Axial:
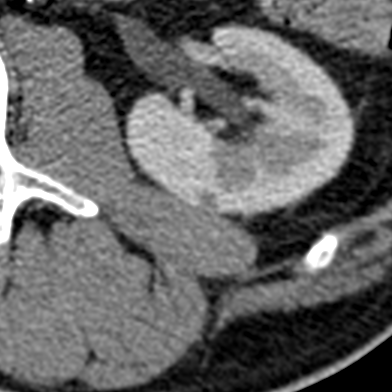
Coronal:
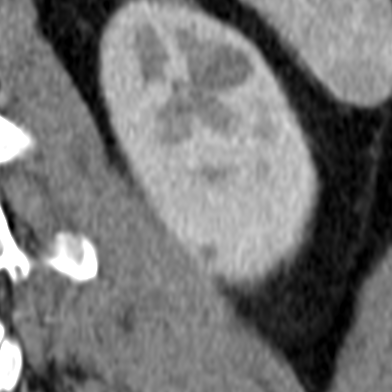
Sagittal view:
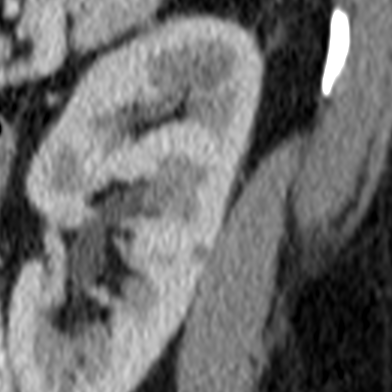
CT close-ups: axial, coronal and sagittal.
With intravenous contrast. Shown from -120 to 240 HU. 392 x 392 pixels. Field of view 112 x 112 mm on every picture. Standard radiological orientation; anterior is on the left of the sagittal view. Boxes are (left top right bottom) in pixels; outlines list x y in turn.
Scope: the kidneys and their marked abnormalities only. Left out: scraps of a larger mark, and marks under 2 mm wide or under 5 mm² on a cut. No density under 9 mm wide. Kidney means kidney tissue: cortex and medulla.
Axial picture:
Left kidney tissue: outline (226 24 245 24 249 30 260 30 292 43 297 51 307 55 315 63 319 64 324 72 328 73 329 77 340 88 344 101 349 103 352 109 356 135 349 159 344 161 343 165 327 184 318 187 309 196 303 196 297 205 291 205 288 208 276 208 273 211 258 211 255 214 222 214 217 209 212 193 201 193 199 195 199 207 193 207 183 202 179 196 163 189 155 181 150 181 136 162 133 150 127 146 127 113 133 109 139 100 152 93 163 94 171 102 187 109 192 117 199 118 214 133 214 139 219 142 231 142 243 138 251 127 261 126 265 122 262 113 252 107 268 104 268 95 262 83 246 73 233 72 232 68 223 62 220 53 215 51 211 44 211 32 221 30), cut through its middle third.
7 x 5 mm lesion of the left kidney, posteromedial part, at (197 191 219 215).
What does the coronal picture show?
Left kidney tissue: outline (124 0 187 0 203 8 222 19 232 28 240 31 261 52 277 83 286 93 287 100 300 129 310 145 317 173 317 200 307 241 288 264 281 269 275 270 263 280 256 281 249 286 228 286 216 280 203 264 203 261 216 257 215 250 211 246 208 246 200 252 198 260 191 258 169 236 125 164 107 114 100 83 100 41 103 30 108 20).
Lesion of the left kidney, medial part, 5 x 4 mm, at (198 243 219 262).
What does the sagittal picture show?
Left kidney tissue: outline (188 13 207 13 220 18 233 19 241 28 249 30 262 62 262 76 259 84 259 100 253 116 250 142 247 152 241 158 226 216 220 226 217 240 213 248 209 249 200 244 193 252 196 258 206 261 206 267 201 280 194 290 185 319 171 336 164 351 150 367 141 383 132 391 21 391 15 381 9 347 9 309 20 269 27 263 38 262 48 267 56 279 64 282 64 298 55 316 55 328 58 332 67 337 72 337 77 333 93 331 107 319 107 298 116 296 122 290 130 275 130 245 134 226 141 214 140 208 117 207 114 205 118 198 131 189 121 182 115 182 102 187 88 199 86 206 69 209 60 222 47 223 34 208 24 189 25 179 30 173 34 155 45 136 59 120 60 115 72 99 88 70 110 51 120 49 130 41 142 38 150 31 161 27 174 16 179 17).
The left kidney has a lesion of 6 x 4 mm, posterior middle third, at (191 242 214 261).
Axial (197 191 219 215), coronal (198 243 219 262) and sagittal (191 242 214 261) show the same lesion: left kidney, posteromedial middle third, 5 x 6 x 4 mm (transverse x AP x craniocaudal).